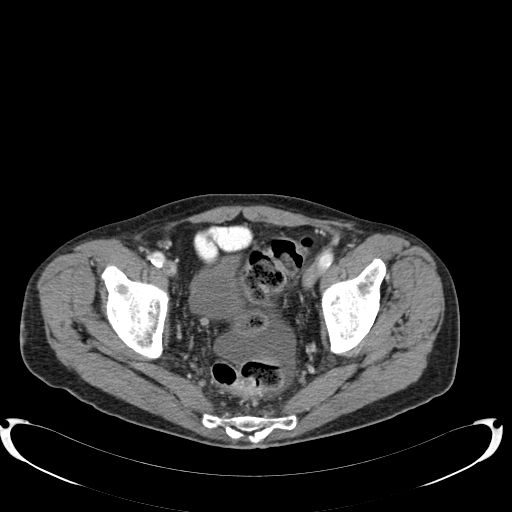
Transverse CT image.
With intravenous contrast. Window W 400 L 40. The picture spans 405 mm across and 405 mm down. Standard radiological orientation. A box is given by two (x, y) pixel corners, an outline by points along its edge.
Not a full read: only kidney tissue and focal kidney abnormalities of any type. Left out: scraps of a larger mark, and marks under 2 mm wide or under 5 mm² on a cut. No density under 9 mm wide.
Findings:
This slice is roughly 12 cm below the level of the kidney and shows no kidney.